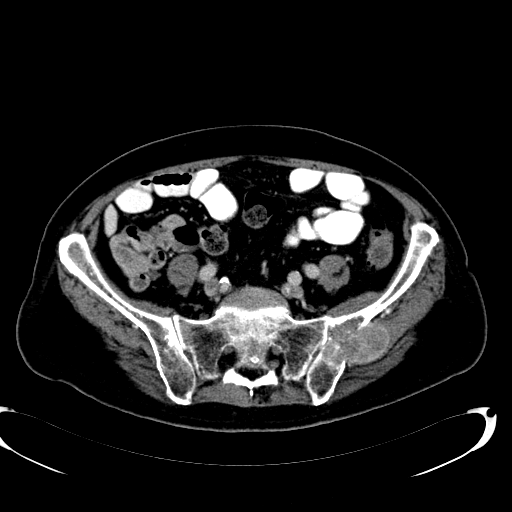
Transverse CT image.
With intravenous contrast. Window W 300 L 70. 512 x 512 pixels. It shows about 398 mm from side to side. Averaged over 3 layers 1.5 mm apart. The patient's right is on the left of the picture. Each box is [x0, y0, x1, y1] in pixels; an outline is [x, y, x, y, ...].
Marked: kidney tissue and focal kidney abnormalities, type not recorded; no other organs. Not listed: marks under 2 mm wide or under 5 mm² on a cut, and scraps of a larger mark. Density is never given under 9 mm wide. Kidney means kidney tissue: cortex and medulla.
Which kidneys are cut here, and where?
The slice lies below the level of the kidneys, by about 9 cm; no kidney tissue is cut.
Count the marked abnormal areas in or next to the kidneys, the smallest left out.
None.